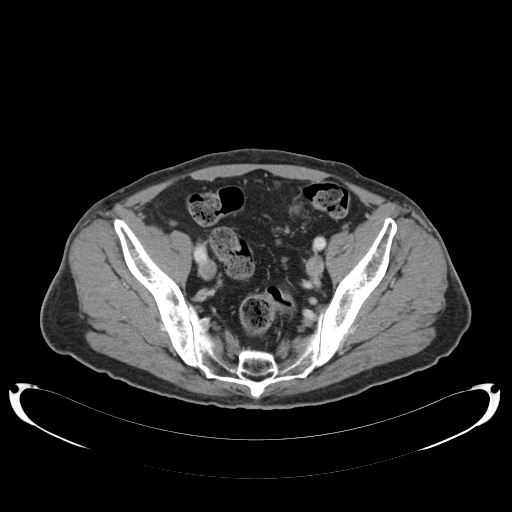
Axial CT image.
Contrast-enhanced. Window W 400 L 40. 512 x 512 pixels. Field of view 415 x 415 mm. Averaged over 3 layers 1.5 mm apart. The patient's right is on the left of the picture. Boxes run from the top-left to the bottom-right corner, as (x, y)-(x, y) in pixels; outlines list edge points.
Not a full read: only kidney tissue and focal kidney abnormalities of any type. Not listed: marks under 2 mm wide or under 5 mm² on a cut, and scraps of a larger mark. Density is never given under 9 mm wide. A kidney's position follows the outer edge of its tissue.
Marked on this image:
This slice is roughly 12 cm below the level of the kidneys and shows no kidney.